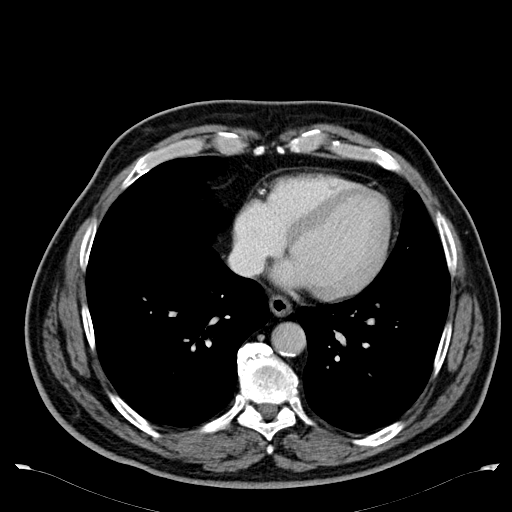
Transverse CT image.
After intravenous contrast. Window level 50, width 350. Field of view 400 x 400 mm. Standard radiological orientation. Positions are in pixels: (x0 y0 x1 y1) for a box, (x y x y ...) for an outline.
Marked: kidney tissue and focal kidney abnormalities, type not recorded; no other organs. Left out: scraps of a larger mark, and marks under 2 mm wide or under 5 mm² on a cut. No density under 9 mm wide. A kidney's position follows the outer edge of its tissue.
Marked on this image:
No kidney is on this slice, which lies about 8 cm above the level of the kidneys.